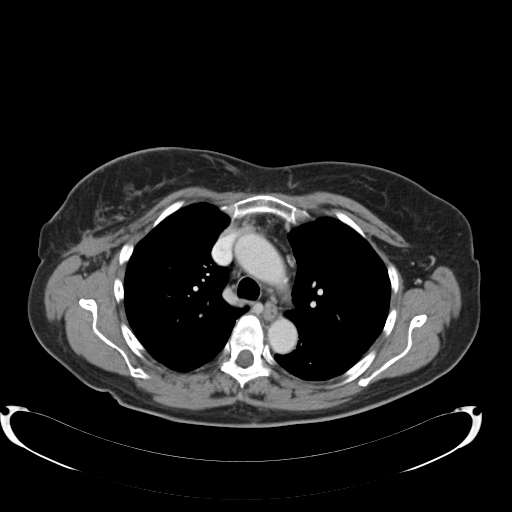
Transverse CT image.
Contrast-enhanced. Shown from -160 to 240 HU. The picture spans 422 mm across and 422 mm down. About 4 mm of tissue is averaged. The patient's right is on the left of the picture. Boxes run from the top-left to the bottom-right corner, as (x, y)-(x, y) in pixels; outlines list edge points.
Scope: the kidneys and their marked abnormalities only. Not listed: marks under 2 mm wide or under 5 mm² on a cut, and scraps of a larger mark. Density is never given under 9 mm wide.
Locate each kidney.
No kidney is on this slice, which lies about 16 cm above the level of the kidneys.
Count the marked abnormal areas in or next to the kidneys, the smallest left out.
None.